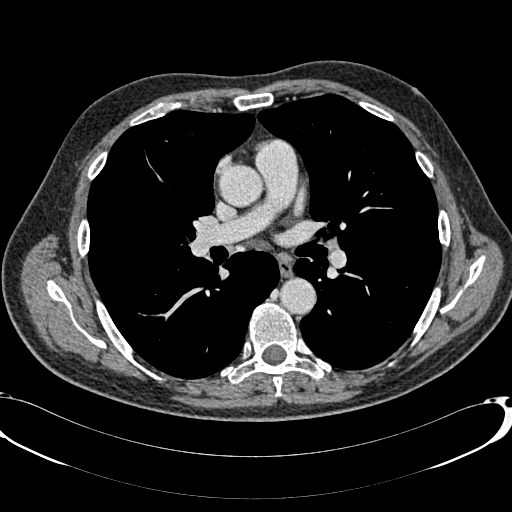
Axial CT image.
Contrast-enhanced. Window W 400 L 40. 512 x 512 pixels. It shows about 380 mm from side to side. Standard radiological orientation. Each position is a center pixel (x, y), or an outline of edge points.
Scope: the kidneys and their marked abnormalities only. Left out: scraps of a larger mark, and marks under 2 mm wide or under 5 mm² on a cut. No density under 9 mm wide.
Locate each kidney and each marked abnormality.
The slice lies above the level of the kidneys, by about 12 cm; no kidney tissue is cut.